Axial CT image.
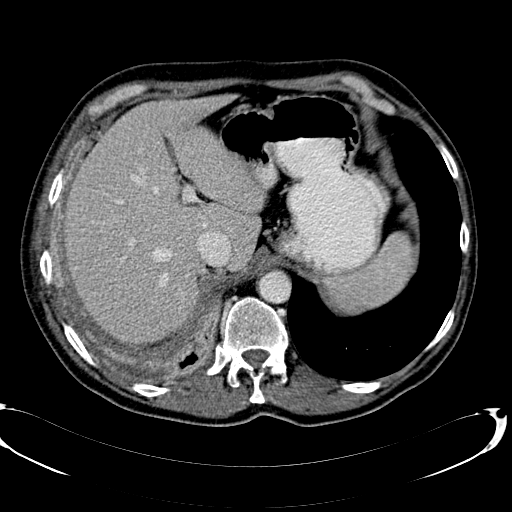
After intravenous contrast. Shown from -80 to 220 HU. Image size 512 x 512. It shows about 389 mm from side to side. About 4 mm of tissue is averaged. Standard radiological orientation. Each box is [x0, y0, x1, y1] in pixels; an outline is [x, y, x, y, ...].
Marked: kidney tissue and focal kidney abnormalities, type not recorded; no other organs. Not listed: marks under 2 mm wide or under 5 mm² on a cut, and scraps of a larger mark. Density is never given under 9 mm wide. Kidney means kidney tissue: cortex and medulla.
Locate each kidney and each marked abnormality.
No kidney is on this slice, which lies less than 3 cm above the level of the kidney.